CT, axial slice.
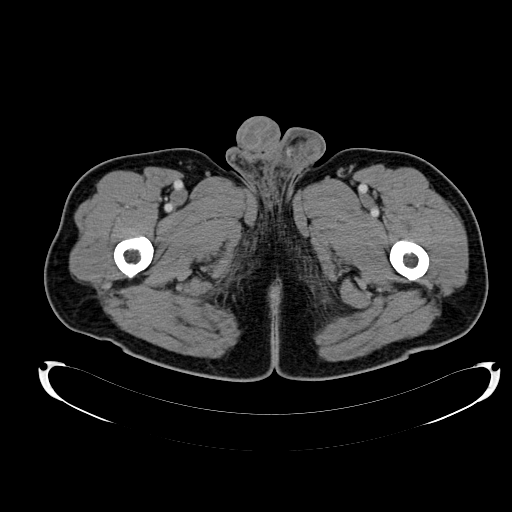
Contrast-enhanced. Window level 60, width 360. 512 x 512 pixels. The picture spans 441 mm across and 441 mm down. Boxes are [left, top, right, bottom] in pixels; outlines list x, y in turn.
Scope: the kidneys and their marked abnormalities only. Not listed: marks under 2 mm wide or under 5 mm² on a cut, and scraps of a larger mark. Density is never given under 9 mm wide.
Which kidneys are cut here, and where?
This slice is about 25 cm below the level of the kidneys and shows no kidney.
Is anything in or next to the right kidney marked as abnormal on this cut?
No.
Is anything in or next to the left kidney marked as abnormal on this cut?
No.